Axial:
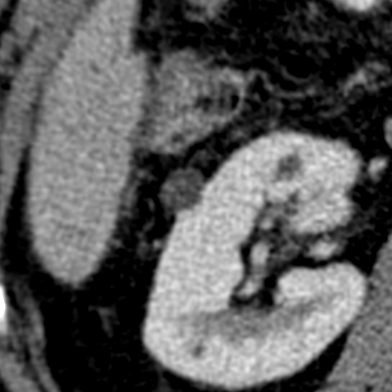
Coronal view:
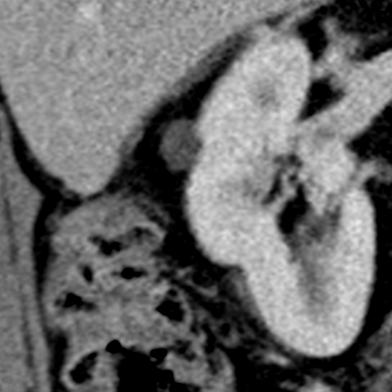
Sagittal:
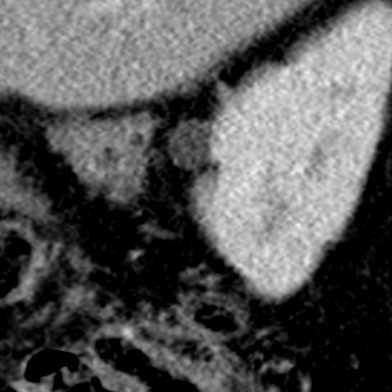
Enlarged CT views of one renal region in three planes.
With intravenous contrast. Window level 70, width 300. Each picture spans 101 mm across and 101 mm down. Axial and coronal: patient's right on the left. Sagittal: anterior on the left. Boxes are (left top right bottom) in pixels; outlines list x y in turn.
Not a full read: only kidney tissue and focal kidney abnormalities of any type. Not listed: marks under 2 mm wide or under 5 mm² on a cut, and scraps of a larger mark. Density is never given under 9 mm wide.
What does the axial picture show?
Right kidney tissue: outline (275 131 307 131 314 139 332 137 355 157 359 173 349 188 337 194 328 194 306 186 285 188 249 223 243 231 242 245 237 253 238 277 225 307 227 322 240 332 248 332 268 323 272 319 276 307 275 291 284 278 296 272 309 271 328 264 347 263 361 270 370 281 370 295 342 332 320 354 309 364 289 375 265 385 243 389 232 389 186 379 170 367 158 364 155 360 152 361 143 345 144 324 156 273 174 229 186 212 200 201 203 189 228 161 241 151 253 147 272 135), at the level of its mid portion.
12 x 10 mm abnormality of the right kidney, anterolateral part, at (161 169 210 218); mean about 10 HU, near water density. Right renal abnormality, at (192 342 207 358); smaller than 5 mm in this plane. Right renal abnormality, at (273 153 302 181); seen only at its margin on this cut.
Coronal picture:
Right kidney tissue: outline (263 30 277 30 292 37 305 56 310 78 302 115 297 125 282 141 277 151 277 157 282 161 298 160 308 157 328 145 337 145 348 150 356 157 354 169 365 194 376 208 376 269 371 284 366 319 359 337 353 344 348 349 329 356 314 356 291 349 261 318 237 286 215 266 207 255 195 227 189 200 194 167 203 148 198 131 198 119 207 97 220 79 242 58 254 35).
12 x 10 mm abnormality of the right kidney, lateral mid portion, at (161 120 205 170).
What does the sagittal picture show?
Right kidney tissue: outline (368 7 391 9 391 81 386 93 383 125 376 156 364 177 360 191 350 207 343 225 324 257 310 275 297 288 287 293 249 291 237 278 212 231 210 209 206 201 206 192 213 183 219 167 216 157 215 130 221 113 229 97 251 75 273 62 281 54 314 42 334 31 353 12).
Abnormality of the right kidney, anterior mid portion, 13 x 11 mm, at (169 119 216 171).
The abnormality at (161 169 210 218) (axial), (161 120 205 170) (coronal) and (169 119 216 171) (sagittal) is one and the same: right kidney, anterolateral mid portion, transverse 12 mm, AP 12 mm, craniocaudal 12 mm.